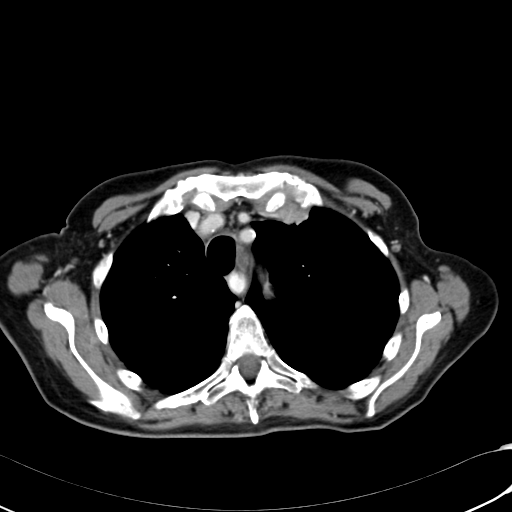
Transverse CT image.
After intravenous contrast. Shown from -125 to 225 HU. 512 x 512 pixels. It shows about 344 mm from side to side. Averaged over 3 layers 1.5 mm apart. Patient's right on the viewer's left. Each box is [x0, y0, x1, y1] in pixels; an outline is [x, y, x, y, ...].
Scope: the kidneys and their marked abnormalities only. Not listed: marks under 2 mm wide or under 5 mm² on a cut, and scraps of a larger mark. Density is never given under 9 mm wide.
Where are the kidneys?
The slice lies above the level of the kidneys, by about 18 cm; no kidney tissue is cut.
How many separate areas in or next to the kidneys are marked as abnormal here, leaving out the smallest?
None.